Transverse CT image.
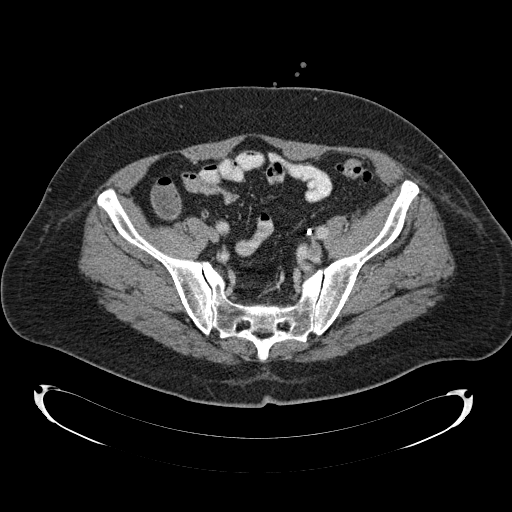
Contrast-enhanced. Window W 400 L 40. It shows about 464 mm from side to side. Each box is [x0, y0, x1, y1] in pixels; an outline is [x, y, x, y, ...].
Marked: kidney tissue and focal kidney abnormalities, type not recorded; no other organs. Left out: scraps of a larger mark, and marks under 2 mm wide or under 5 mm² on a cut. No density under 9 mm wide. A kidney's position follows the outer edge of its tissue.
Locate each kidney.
The slice lies below the level of the kidneys, by roughly 11 cm; no kidney tissue is cut.
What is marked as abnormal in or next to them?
None.